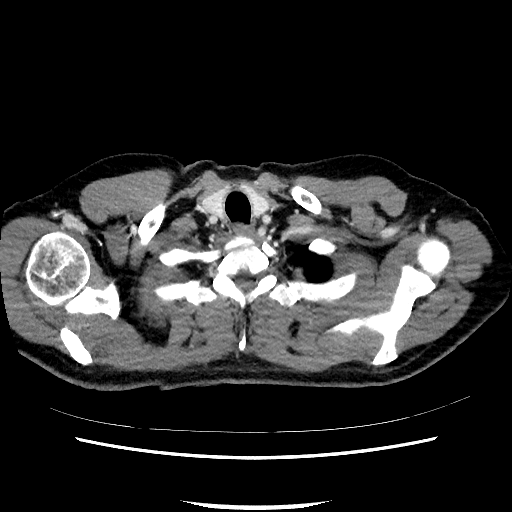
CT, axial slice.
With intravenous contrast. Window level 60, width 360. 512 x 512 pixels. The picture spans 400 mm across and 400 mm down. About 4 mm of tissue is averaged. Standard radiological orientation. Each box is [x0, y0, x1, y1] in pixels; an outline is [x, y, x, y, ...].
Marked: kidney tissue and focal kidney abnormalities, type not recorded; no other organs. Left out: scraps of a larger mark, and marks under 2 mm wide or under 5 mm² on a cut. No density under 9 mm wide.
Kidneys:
No kidney is on this slice, which lies about 26 cm above the level of the kidneys.